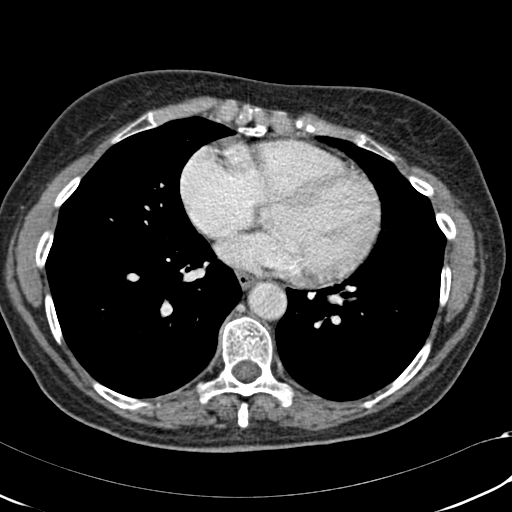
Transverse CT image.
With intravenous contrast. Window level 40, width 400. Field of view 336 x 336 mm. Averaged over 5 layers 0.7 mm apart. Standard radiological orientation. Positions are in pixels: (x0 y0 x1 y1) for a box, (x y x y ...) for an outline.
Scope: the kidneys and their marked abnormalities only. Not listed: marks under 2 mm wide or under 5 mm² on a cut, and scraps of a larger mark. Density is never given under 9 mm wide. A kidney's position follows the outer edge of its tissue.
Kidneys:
No kidney is on this slice, which lies about 9 cm above the level of the kidneys.